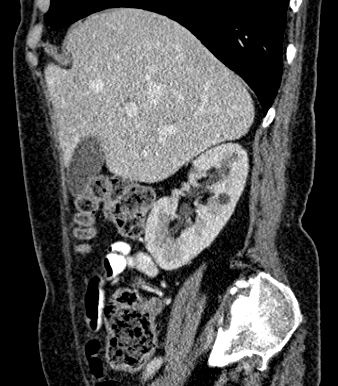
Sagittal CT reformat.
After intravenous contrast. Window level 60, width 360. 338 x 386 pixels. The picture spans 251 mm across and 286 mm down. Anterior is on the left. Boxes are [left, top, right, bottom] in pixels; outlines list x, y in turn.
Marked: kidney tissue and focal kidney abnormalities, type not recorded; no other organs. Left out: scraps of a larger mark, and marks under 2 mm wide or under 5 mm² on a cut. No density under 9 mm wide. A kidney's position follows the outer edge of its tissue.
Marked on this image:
The right renal parenchyma is at [143, 140, 250, 273].
Focal abnormality of the right kidney, posterior part, 11 x 9 mm, at [214, 192, 231, 206]; mean about 5 HU, near water density, darker than the nearby kidney tissue (about 130 HU).